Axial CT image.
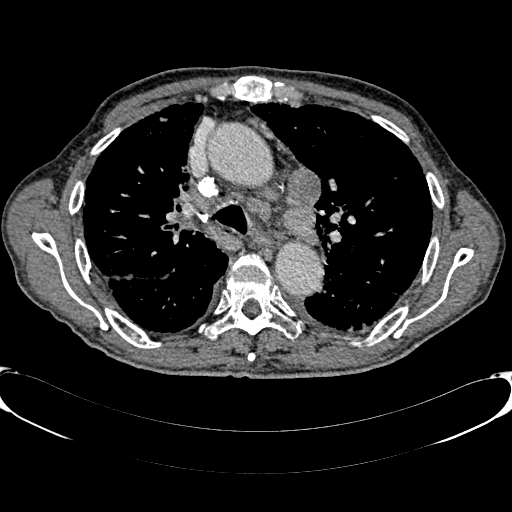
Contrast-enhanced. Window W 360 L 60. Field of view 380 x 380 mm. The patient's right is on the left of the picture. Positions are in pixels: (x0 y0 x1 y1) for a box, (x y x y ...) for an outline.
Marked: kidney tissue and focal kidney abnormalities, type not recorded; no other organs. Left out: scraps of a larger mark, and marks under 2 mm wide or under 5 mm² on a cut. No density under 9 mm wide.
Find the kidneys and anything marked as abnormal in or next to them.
No kidney is on this slice, which lies about 17 cm above the level of the kidneys.